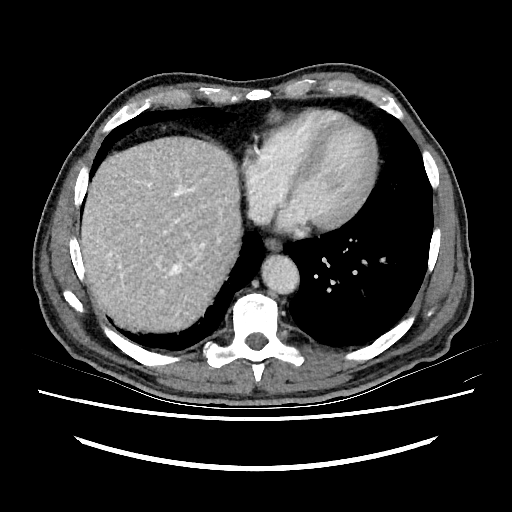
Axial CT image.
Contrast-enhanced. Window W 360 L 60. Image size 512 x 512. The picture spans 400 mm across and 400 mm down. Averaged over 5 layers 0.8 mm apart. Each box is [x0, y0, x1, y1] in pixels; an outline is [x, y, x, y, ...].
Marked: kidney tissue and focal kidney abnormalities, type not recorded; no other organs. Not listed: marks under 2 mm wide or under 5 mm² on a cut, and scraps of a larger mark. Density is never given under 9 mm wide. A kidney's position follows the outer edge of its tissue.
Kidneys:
No kidney is on this slice, which lies about 6 cm above the level of the kidneys.